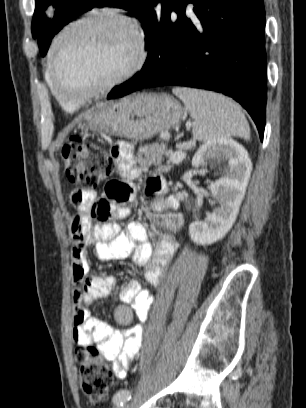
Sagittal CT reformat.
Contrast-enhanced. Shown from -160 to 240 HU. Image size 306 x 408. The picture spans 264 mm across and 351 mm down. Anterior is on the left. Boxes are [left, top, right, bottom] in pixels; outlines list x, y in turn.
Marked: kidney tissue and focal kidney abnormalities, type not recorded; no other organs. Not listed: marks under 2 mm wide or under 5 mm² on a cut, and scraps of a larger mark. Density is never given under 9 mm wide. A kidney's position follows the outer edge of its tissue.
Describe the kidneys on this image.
Left kidney tissue: [187, 136, 254, 248].
The left kidney shows no marked abnormality here.